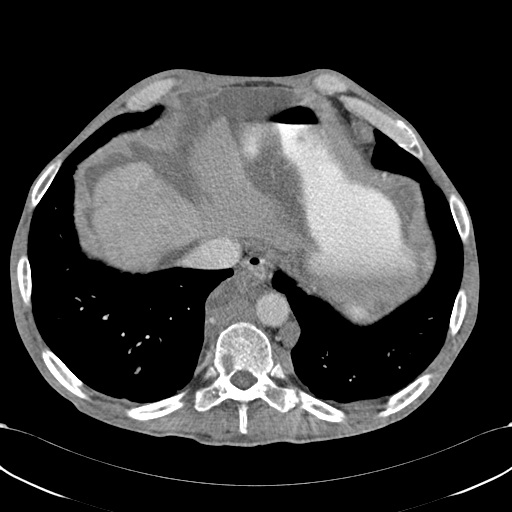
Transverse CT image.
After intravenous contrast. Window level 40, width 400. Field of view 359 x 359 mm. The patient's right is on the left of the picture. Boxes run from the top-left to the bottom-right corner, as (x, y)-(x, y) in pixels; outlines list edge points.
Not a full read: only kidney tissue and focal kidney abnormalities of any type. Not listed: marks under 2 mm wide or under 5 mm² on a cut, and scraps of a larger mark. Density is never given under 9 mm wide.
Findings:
No kidney is on this slice, which lies roughly 9 cm above the level of the kidney.